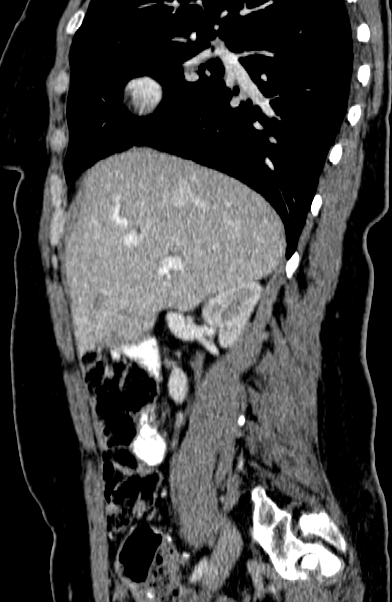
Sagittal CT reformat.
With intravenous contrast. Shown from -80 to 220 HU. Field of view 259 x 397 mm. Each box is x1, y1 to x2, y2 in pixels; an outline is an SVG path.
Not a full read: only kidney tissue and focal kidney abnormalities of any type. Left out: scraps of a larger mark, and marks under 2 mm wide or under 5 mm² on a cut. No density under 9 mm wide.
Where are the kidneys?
Right kidney tissue: in two parts, outline M171 370H183L185 375L189 380L188 397L184 401L174 400L171 397V393L168 388V379Z and outline M249 282H259L264 288L263 295L252 313L248 325L240 337L231 346L224 348L220 344L219 332L203 320V309L207 302L227 288H231L238 284H247Z.
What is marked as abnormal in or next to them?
No lesion is recorded in the right kidney on this cut.